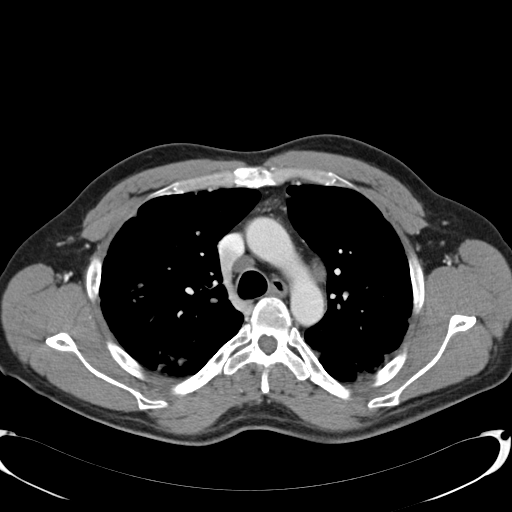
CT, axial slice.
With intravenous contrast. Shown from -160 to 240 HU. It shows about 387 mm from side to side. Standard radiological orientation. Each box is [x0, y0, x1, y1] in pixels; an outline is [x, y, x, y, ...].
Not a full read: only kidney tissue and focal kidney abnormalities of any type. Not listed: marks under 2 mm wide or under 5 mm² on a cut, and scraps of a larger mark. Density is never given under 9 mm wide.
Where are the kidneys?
The slice lies above the level of the kidney, by roughly 17 cm; no kidney tissue is cut.
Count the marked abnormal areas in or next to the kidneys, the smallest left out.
None.